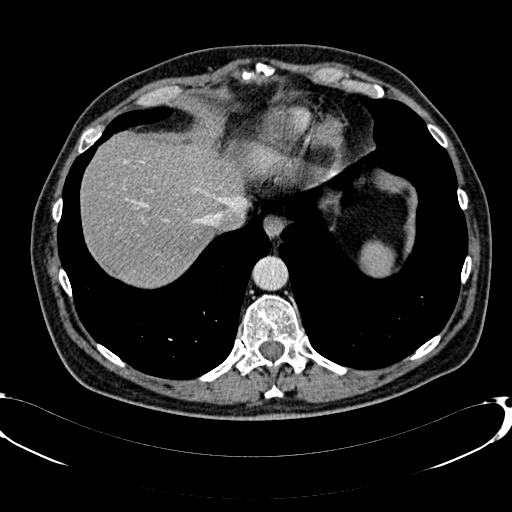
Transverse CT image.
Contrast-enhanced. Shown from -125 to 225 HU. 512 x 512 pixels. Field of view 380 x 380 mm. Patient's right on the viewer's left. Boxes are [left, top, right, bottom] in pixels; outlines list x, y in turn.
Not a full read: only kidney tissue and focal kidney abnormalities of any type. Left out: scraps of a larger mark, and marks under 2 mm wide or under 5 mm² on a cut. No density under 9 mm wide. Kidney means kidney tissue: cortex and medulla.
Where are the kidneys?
No kidney is on this slice, which lies less than 3 cm above the level of the kidneys.
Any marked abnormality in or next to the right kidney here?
No.
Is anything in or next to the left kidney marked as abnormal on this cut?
No.